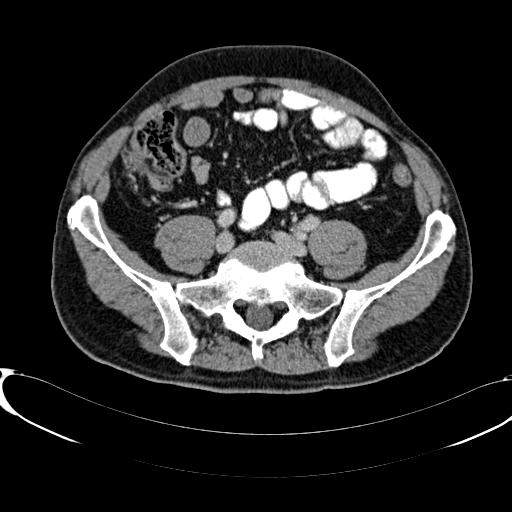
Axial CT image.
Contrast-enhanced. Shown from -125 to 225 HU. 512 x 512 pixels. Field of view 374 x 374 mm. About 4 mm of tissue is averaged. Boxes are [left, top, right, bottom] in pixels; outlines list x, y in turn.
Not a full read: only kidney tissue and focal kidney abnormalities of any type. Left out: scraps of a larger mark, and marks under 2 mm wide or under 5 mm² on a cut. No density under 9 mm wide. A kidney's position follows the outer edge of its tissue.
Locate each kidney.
The slice lies below the level of the kidneys, by about 7 cm; no kidney tissue is cut.
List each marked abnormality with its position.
None.